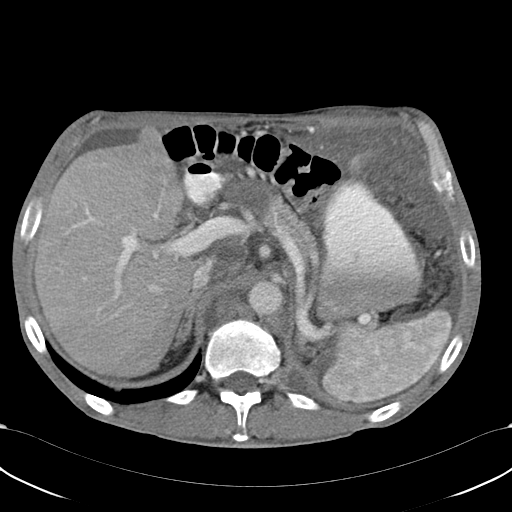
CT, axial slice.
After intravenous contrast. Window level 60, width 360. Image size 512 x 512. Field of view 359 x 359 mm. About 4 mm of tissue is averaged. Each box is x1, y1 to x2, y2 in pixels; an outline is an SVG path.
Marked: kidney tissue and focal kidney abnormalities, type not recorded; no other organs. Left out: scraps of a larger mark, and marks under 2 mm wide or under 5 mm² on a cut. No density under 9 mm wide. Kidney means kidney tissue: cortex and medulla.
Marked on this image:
No kidney is on this slice, which lies less than 3 cm above the level of the kidney.